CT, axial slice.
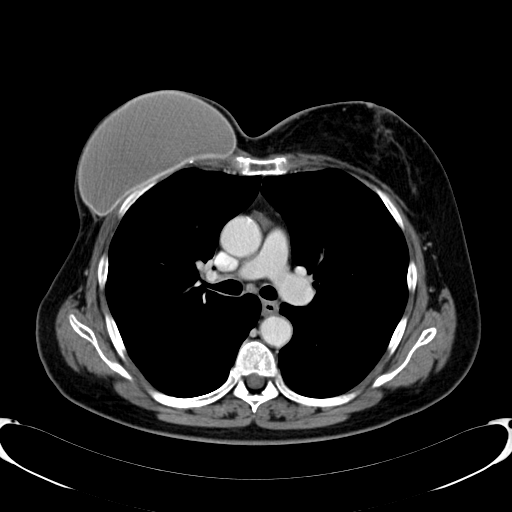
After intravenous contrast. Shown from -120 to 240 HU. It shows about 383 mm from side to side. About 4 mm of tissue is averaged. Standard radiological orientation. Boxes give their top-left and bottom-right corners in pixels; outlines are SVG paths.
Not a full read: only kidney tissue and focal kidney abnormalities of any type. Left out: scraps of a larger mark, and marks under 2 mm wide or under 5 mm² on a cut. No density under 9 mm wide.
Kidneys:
The slice lies above the level of the kidneys, by about 16 cm; no kidney tissue is cut.